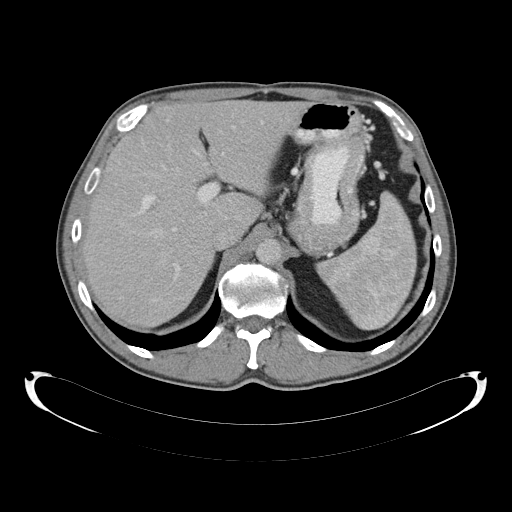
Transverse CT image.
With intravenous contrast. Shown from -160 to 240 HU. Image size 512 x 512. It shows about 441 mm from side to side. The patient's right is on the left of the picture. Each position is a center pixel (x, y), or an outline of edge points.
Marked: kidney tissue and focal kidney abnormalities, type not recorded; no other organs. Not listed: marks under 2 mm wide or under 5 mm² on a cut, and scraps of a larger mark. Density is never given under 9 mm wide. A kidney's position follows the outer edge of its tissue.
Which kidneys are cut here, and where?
The slice lies above the level of the kidneys, by less than 3 cm; no kidney tissue is cut.
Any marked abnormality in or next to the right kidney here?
No.
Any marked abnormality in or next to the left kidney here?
No.